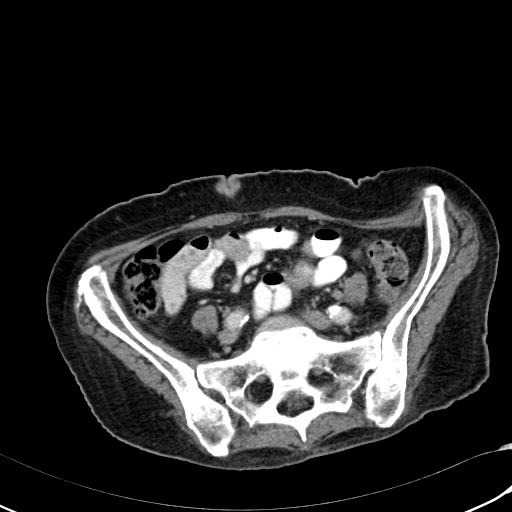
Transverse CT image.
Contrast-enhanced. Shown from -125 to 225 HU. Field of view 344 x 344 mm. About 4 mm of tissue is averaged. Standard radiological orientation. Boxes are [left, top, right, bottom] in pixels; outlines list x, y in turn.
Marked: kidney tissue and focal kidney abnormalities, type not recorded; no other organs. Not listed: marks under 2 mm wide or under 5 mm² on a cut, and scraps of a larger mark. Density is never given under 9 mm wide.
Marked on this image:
This slice is roughly 6 cm below the level of the kidneys and shows no kidney.